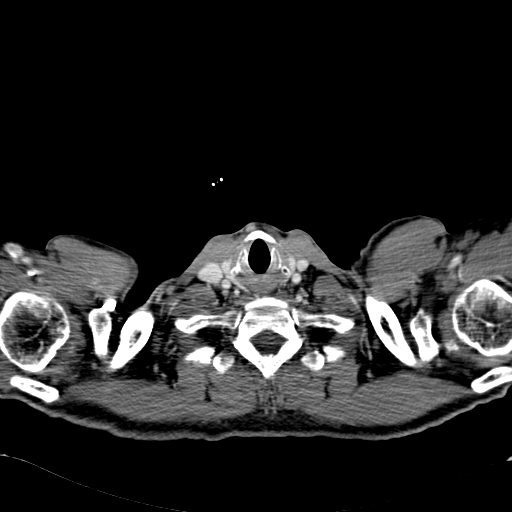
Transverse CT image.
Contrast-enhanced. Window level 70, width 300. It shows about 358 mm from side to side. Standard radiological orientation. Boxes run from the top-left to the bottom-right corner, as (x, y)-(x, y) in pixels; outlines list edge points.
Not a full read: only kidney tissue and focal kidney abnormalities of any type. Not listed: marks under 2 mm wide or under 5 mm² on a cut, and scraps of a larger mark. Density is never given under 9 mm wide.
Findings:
This slice is roughly 28 cm above the level of the kidney and shows no kidney.